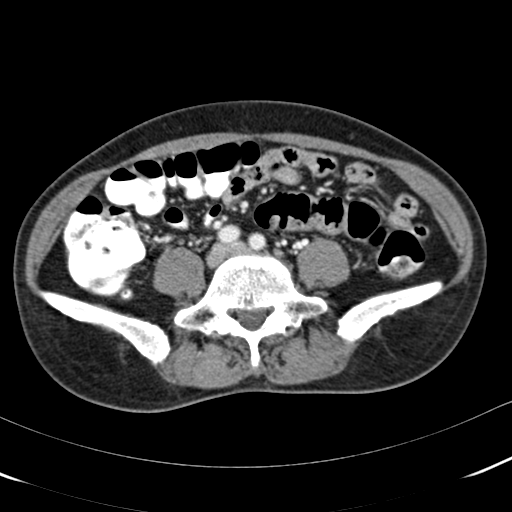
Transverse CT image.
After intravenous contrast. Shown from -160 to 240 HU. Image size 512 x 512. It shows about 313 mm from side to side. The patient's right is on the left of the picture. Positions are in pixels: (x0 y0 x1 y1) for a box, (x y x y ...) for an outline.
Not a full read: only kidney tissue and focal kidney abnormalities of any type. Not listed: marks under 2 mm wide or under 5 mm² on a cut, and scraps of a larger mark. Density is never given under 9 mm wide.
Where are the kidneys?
This slice is about 5 cm below the level of the kidneys and shows no kidney.
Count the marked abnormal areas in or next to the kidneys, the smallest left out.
None.